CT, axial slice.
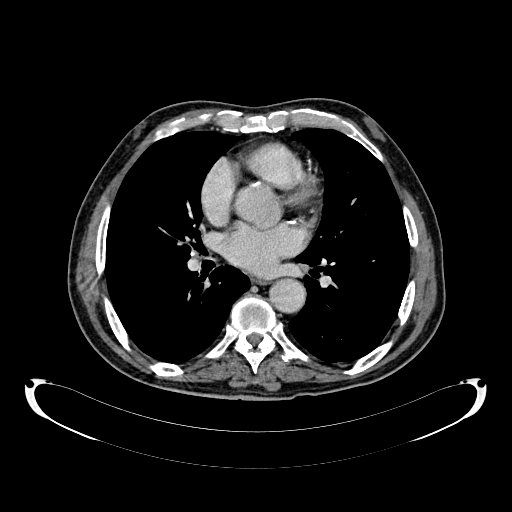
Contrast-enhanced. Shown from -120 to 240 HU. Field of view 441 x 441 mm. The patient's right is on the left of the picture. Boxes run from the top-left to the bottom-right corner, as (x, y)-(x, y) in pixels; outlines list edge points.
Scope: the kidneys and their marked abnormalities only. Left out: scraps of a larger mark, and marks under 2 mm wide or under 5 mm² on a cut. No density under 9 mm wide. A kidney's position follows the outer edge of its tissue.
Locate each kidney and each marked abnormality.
The slice lies above the level of the kidneys, by about 11 cm; no kidney tissue is cut.